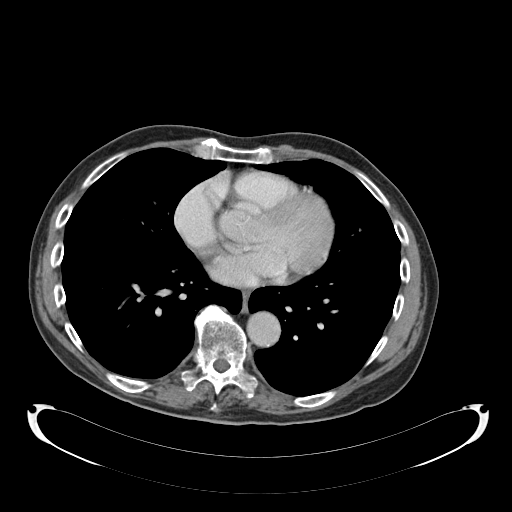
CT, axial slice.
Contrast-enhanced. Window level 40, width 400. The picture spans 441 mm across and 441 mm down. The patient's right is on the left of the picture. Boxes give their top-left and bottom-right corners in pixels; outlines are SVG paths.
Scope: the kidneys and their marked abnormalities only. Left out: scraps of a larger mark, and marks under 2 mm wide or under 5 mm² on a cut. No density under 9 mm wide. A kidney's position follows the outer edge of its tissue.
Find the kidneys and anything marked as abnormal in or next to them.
No kidney is on this slice, which lies roughly 8 cm above the level of the kidneys.